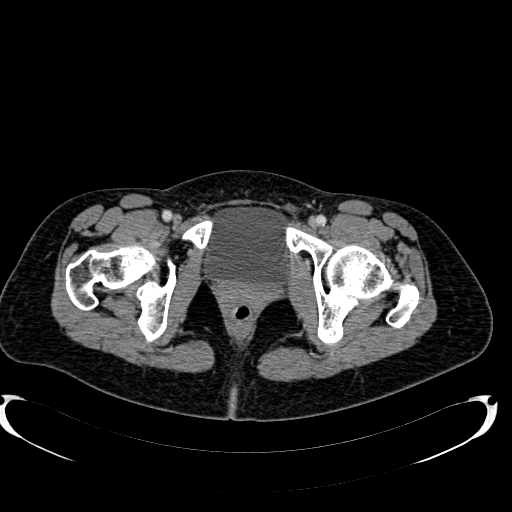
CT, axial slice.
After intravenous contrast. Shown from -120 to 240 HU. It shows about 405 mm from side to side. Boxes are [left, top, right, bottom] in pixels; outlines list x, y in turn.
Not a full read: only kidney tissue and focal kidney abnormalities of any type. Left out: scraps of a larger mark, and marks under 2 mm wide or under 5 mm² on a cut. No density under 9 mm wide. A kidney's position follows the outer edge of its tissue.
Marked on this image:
The slice lies below the level of the kidney, by roughly 19 cm; no kidney tissue is cut.